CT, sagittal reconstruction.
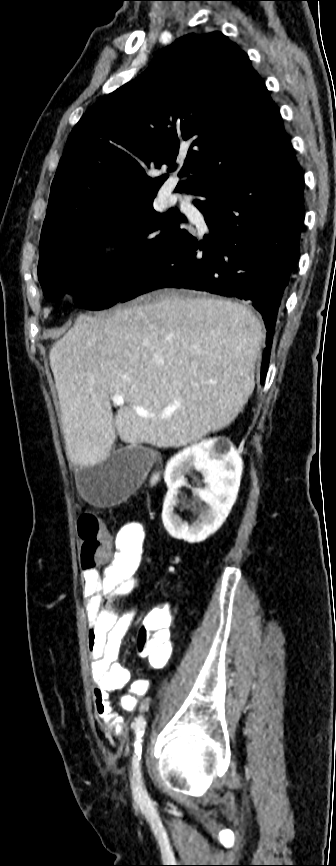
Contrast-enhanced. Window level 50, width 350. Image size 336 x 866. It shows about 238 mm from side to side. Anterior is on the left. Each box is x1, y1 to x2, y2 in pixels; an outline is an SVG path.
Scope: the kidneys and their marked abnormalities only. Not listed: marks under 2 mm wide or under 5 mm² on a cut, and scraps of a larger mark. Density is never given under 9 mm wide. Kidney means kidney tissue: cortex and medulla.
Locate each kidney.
Right kidney tissue: outline M212 438L218 439L213 446L214 452L218 455L226 454L230 450L231 445L234 446L239 458L244 465L243 473L240 479L237 496L228 515L222 524L206 539L198 543H190L186 540L174 537L164 525L162 519V508L168 491V486L164 480V475L167 470L168 463L183 448L192 446L203 440Z.
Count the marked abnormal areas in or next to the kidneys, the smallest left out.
One.
- The right kidney has a focal abnormality of 14 x 13 mm, posterior part, at x1=212 y1=435 x2=232 y2=457; average density 10 HU, hypodense to the adjacent parenchyma (190 HU).